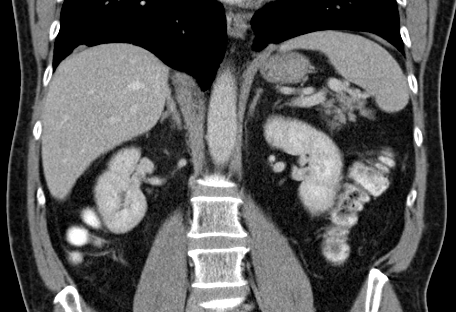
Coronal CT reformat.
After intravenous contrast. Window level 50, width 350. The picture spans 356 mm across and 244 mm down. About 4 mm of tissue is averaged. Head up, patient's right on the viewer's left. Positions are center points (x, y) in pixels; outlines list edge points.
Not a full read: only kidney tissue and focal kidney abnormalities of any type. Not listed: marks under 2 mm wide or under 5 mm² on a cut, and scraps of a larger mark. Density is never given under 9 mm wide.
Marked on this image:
Right kidney tissue: outline (126, 148) (136, 148) (139, 152) (139, 158) (135, 163) (129, 176) (134, 180) (137, 188) (145, 197) (146, 209) (140, 222) (132, 229) (125, 233) (116, 233) (109, 229) (104, 220) (104, 217) (96, 201) (95, 188) (100, 176) (107, 169) (112, 158). Left kidney tissue: outline (274, 118) (295, 119) (313, 127) (326, 135) (333, 142) (340, 153) (342, 159) (342, 178) (337, 189) (336, 198) (332, 206) (326, 211) (322, 213) (311, 213) (305, 208) (300, 197) (300, 189) (302, 181) (308, 176) (309, 173) (309, 158) (306, 154) (291, 154) (288, 152) (283, 152) (273, 146) (272, 142) (267, 138) (266, 128) (269, 121).
No lesion is recorded in either kidney on this cut.